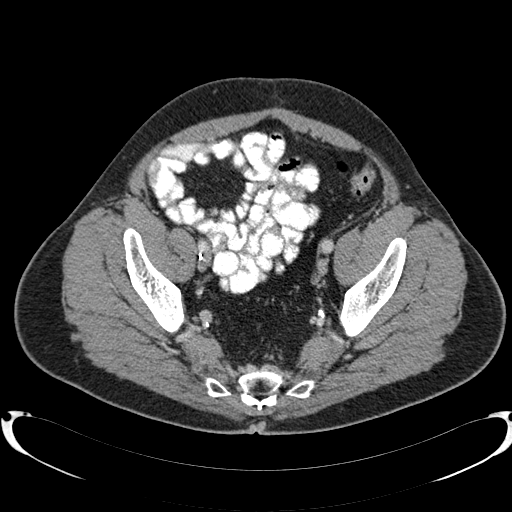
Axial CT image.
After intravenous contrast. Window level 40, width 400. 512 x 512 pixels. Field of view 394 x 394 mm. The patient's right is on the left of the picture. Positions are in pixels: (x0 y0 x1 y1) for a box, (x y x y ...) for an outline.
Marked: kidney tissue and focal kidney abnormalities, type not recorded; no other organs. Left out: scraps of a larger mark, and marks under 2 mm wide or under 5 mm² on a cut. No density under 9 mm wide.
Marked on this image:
This slice is about 12 cm below the level of the kidneys and shows no kidney.